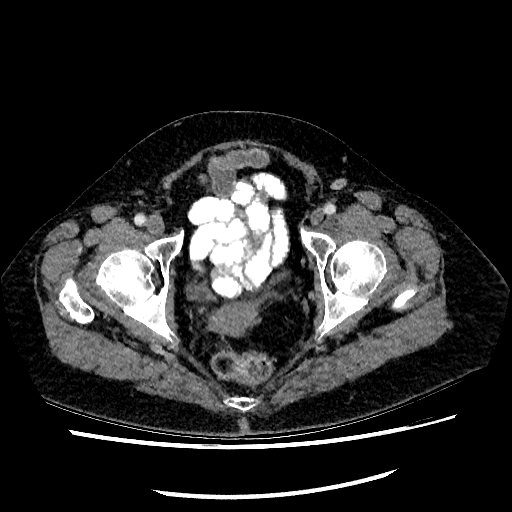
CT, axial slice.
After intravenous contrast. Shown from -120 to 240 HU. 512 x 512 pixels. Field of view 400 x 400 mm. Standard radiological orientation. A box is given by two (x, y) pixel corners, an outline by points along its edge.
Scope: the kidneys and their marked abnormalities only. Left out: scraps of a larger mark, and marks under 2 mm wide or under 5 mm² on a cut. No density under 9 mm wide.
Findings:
The slice lies below the level of the kidneys, by roughly 14 cm; no kidney tissue is cut.